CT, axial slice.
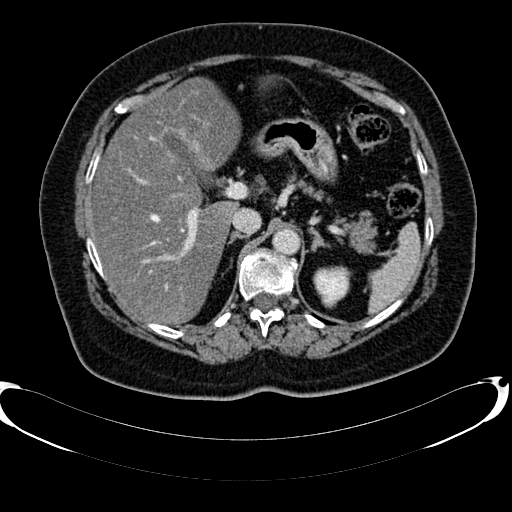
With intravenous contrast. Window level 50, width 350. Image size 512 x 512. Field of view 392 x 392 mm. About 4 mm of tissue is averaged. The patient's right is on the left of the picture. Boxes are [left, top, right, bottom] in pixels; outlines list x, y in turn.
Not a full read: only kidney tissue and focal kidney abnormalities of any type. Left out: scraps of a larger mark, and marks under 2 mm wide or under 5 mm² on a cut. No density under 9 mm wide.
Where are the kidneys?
The right kidney is not seen on this cut. Left kidney [313, 267, 351, 307]; the slice crosses its upper third.
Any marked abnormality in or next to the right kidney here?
No.
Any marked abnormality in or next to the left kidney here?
No. No lesion is recorded in the left kidney on this cut.